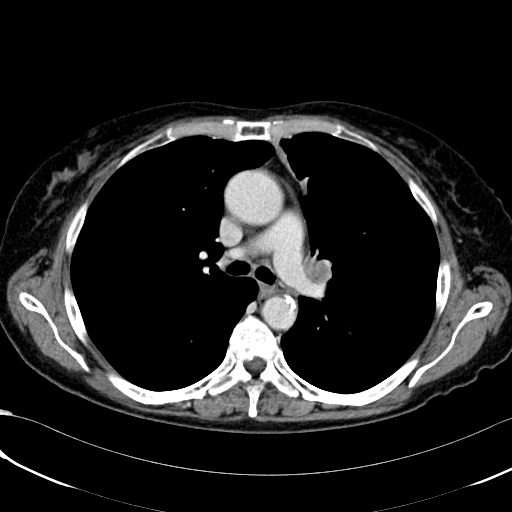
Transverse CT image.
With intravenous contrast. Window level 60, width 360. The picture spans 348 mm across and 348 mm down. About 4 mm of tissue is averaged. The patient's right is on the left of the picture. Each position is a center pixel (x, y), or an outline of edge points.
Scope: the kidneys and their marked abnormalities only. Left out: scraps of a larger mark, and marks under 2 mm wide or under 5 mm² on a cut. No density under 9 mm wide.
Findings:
No kidney is on this slice, which lies about 17 cm above the level of the kidneys.